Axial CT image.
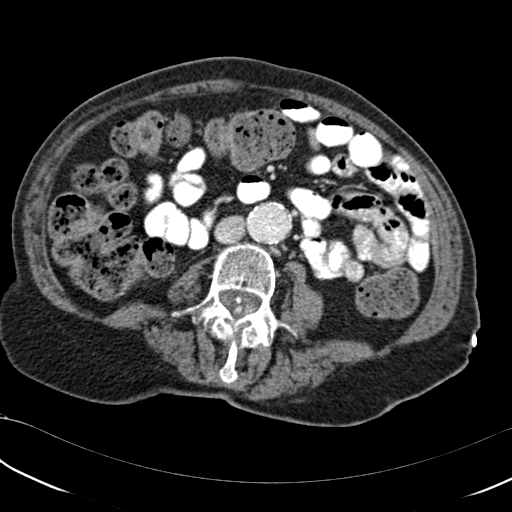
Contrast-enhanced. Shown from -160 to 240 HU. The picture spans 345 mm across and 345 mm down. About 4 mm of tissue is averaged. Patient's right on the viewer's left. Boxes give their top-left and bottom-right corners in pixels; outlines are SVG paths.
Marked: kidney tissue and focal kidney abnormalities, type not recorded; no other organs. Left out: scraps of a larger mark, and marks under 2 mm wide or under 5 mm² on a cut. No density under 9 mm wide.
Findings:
No kidney is on this slice, which lies less than 3 cm below the level of the kidney.